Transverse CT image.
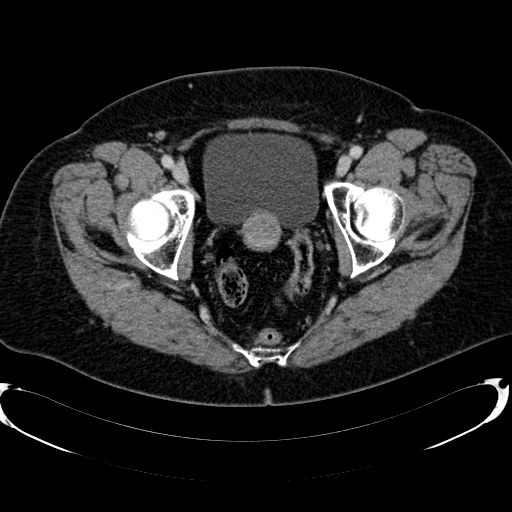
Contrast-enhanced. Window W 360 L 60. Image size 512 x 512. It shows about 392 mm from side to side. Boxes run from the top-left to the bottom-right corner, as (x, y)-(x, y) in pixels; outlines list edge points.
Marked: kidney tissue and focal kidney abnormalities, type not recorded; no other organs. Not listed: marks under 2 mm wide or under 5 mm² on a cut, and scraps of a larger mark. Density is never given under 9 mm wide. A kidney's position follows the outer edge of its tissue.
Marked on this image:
The slice lies below the level of the kidneys, by about 15 cm; no kidney tissue is cut.